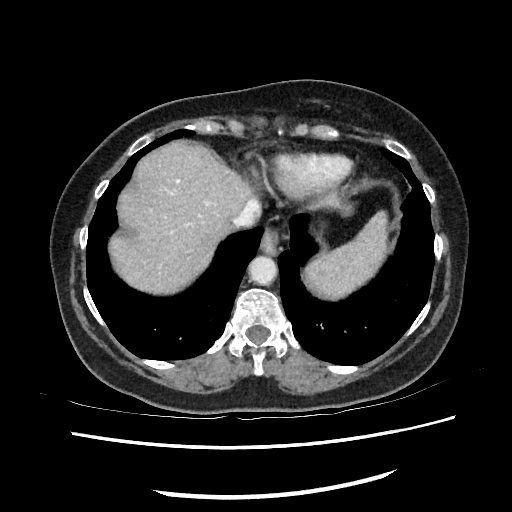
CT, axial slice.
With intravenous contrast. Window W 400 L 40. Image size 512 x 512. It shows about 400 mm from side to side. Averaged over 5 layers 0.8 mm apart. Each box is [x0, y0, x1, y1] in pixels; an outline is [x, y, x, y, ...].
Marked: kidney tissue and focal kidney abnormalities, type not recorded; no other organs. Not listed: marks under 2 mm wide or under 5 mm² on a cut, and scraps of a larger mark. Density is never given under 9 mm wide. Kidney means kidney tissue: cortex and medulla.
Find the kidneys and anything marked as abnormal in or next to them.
The slice lies above the level of the kidneys, by about 3 cm; no kidney tissue is cut.